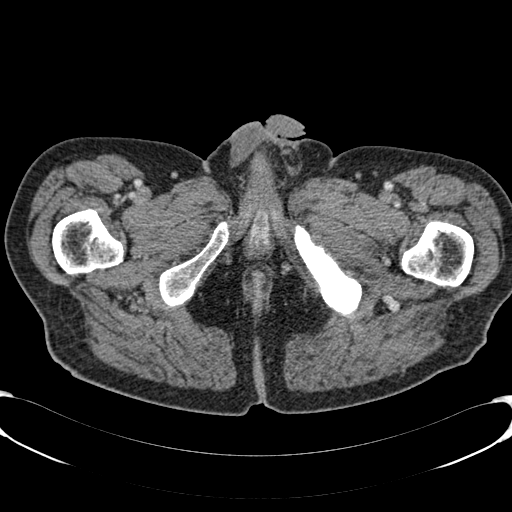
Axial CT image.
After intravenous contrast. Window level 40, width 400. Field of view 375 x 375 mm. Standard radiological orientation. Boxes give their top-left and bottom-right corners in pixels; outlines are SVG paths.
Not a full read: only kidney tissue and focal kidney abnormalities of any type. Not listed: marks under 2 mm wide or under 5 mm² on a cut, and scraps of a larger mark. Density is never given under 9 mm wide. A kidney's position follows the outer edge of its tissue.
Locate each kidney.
The slice lies below the level of the kidneys, by roughly 23 cm; no kidney tissue is cut.
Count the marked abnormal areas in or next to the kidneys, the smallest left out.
None.